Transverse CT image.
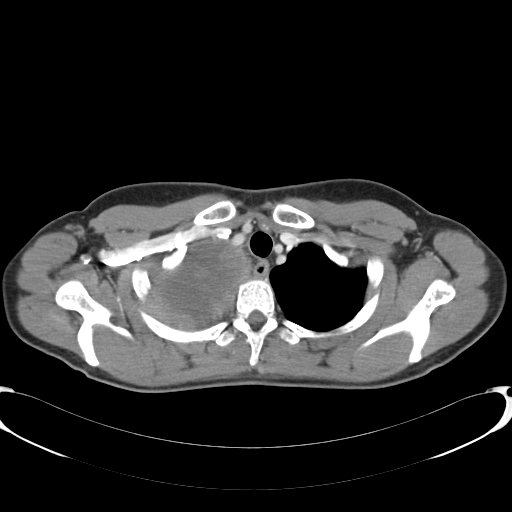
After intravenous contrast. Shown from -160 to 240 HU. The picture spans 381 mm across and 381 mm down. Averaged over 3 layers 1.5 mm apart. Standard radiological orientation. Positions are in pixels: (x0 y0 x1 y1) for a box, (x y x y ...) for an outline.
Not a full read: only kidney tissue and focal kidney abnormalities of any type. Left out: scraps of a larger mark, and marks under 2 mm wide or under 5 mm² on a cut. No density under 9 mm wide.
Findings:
The slice lies above the level of the kidneys, by roughly 23 cm; no kidney tissue is cut.